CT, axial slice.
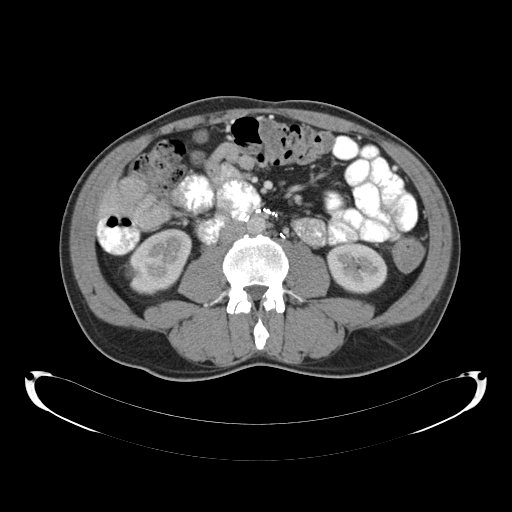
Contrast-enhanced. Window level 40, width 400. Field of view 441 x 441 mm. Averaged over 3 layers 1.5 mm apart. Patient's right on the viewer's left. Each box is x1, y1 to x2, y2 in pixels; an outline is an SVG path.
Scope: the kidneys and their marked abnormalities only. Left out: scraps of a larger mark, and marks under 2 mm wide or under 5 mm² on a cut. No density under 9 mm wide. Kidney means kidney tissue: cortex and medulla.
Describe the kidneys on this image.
Right kidney tissue: outline M169 229L185 232L192 241V247L190 248L186 264L182 268L178 280L171 287L155 291L153 294L140 293L132 287L127 279L134 278L139 272L136 270L125 271V267L130 261L132 254L146 239L153 235H156L161 231Z, at the level of its lower pole. Left kidney tissue: outline M345 244L366 245L381 255L385 264L387 265V277L385 278V281L380 287L370 291L369 293H354L353 291L341 287L334 280L330 271L329 262L327 261V255L329 254L332 248Z; the slice crosses its lower pole.
The right kidney has a lesion of 10 mm, lateral part, at x1=126 y1=269 x2=140 y2=279.
No lesion is recorded in the left kidney on this cut.